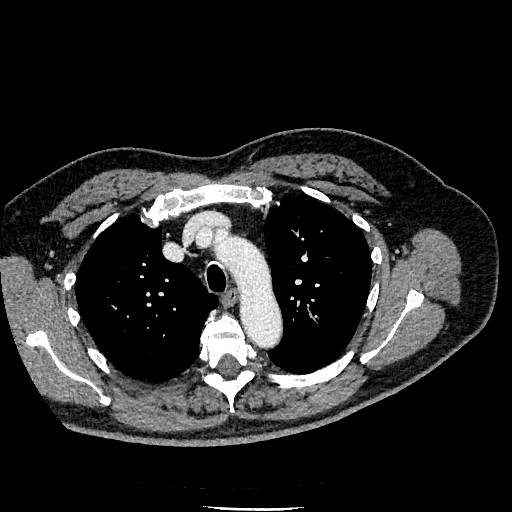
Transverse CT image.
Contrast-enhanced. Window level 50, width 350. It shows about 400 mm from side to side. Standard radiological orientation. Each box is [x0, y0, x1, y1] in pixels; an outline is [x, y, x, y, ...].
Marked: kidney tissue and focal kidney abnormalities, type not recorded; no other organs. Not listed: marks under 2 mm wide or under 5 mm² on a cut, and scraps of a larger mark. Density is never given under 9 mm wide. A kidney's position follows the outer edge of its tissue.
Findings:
No kidney is on this slice, which lies about 17 cm above the level of the kidney.